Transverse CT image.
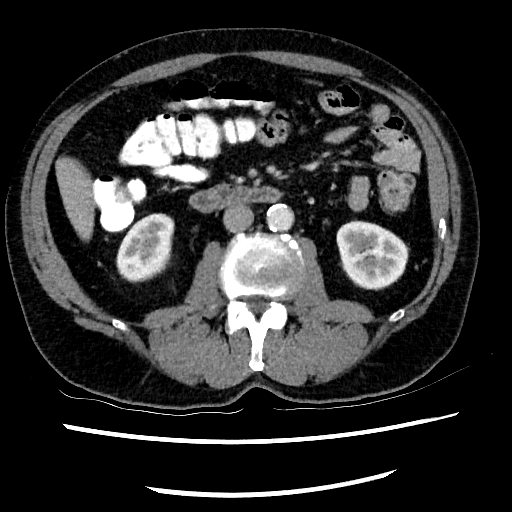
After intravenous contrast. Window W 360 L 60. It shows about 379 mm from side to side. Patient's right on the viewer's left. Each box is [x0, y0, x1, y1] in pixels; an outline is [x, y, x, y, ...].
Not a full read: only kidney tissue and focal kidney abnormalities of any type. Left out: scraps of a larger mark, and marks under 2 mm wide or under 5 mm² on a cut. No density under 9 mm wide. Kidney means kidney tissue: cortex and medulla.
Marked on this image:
Right kidney tissue: [116, 211, 176, 283]. Left kidney tissue: [334, 220, 410, 291], cut through its lower pole.
No focal abnormality is recorded in either kidney on this cut.